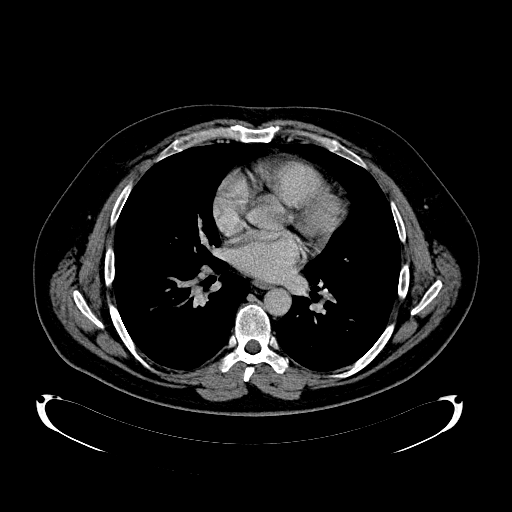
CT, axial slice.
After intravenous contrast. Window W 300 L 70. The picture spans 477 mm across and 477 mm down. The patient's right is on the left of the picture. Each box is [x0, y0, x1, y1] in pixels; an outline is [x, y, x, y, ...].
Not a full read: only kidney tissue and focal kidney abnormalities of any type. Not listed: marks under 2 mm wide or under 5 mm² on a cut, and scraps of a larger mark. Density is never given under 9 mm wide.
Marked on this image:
This slice is roughly 13 cm above the level of the kidneys and shows no kidney.